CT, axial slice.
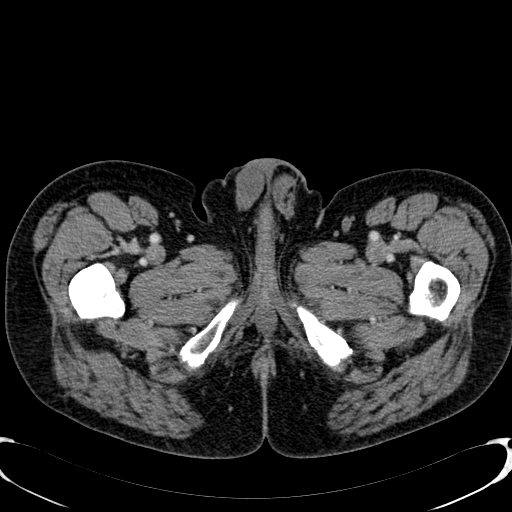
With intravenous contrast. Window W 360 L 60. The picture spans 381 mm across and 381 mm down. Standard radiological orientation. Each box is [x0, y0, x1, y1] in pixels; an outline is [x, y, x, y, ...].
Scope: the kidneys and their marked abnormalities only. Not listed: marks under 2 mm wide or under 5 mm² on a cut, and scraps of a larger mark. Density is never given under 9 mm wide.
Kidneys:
No kidney is on this slice, which lies roughly 24 cm below the level of the kidneys.